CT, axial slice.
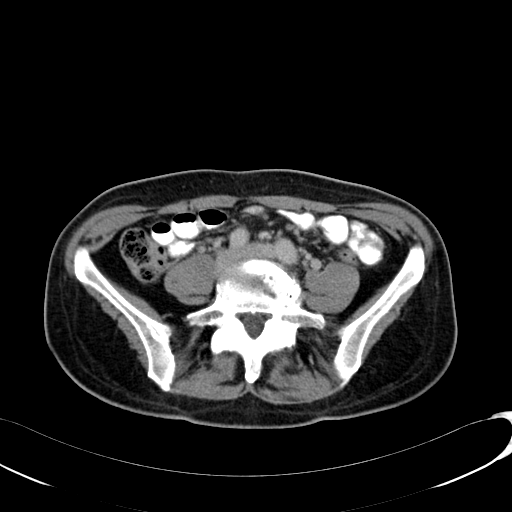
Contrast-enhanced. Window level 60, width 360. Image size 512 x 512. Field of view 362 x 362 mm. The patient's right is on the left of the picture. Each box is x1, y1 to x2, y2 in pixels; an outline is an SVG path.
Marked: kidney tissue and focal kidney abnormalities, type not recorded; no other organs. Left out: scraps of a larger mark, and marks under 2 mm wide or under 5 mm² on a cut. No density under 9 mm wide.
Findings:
This slice is roughly 6 cm below the level of the kidneys and shows no kidney.